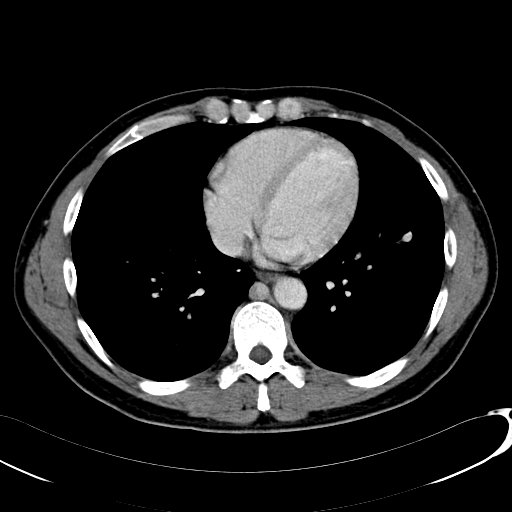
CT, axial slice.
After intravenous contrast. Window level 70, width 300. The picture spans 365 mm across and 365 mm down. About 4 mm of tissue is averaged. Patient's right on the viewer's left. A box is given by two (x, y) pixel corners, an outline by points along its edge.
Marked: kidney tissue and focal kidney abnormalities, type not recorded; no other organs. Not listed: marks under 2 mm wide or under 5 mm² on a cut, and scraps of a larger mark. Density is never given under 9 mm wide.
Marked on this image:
The slice lies above the level of the kidneys, by roughly 9 cm; no kidney tissue is cut.